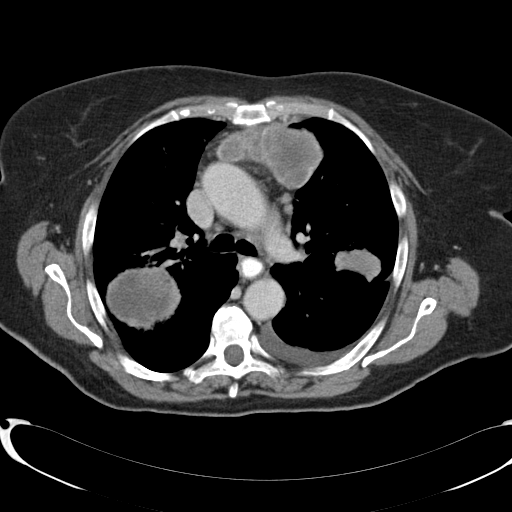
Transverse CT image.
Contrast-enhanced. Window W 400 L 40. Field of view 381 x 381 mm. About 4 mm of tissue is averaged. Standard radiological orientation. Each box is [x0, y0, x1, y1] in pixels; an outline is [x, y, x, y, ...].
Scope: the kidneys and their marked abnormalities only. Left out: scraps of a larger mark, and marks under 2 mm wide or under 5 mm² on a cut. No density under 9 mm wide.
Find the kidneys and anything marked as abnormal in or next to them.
No kidney is on this slice, which lies about 16 cm above the level of the kidneys.